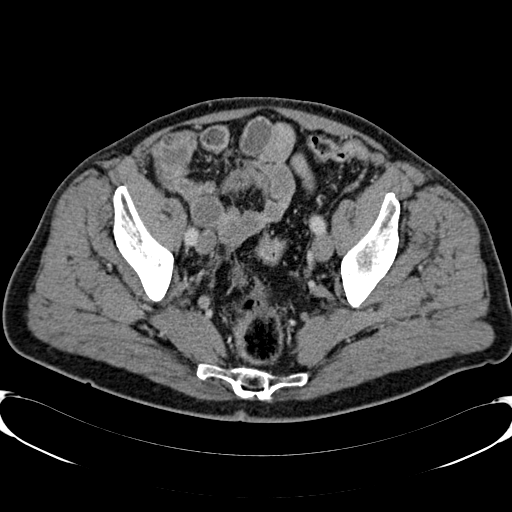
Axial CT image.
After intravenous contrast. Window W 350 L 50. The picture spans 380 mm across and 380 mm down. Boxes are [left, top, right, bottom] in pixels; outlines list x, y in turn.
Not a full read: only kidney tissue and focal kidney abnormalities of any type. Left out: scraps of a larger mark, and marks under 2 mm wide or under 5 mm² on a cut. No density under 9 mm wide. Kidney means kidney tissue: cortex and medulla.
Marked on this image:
No kidney is on this slice, which lies roughly 11 cm below the level of the kidneys.